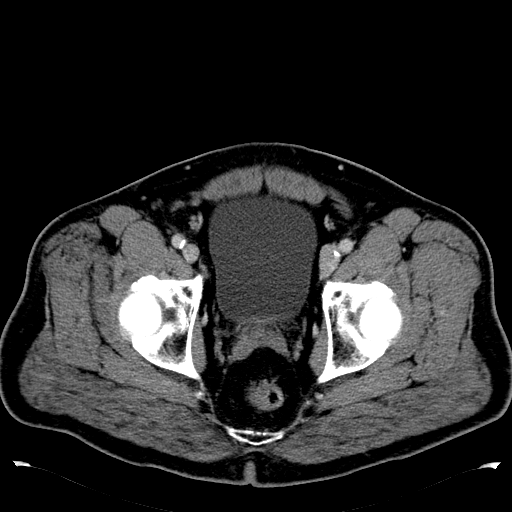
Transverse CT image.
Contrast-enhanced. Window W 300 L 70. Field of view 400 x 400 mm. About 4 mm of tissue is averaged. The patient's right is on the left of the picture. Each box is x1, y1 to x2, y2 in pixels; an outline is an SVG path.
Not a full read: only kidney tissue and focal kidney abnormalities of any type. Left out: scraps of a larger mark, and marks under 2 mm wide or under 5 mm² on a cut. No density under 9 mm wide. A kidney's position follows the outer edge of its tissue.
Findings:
No kidney is on this slice, which lies roughly 16 cm below the level of the kidneys.